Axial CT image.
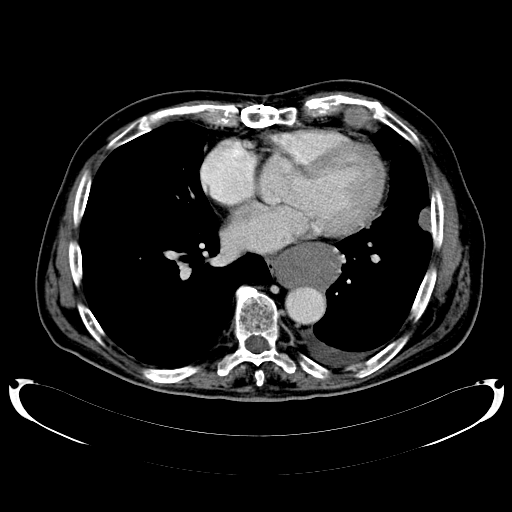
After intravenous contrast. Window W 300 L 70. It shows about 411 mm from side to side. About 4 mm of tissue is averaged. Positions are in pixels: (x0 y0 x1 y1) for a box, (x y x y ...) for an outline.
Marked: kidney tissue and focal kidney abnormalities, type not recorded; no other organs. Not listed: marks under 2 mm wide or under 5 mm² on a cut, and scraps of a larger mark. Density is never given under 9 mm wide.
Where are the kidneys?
This slice is roughly 10 cm above the level of the kidneys and shows no kidney.
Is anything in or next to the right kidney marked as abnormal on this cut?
No.
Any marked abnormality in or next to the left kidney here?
No.